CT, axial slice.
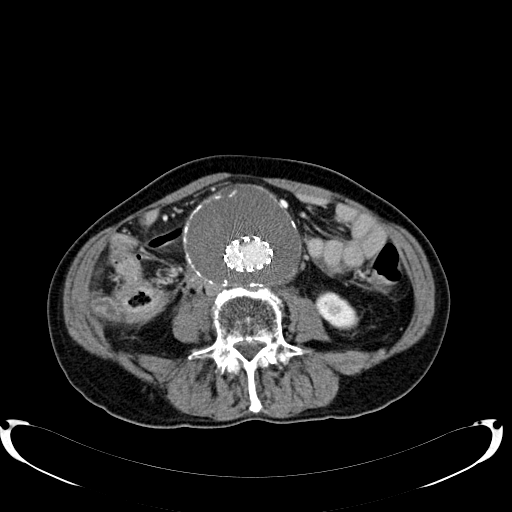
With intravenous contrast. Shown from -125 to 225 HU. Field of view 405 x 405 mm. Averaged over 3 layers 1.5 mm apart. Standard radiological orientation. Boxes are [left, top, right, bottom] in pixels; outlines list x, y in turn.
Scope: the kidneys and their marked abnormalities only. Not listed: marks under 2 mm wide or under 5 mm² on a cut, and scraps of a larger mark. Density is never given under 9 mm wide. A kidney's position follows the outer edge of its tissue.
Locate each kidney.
No right kidney on this image. The left renal parenchyma is at [315, 290, 360, 331], at the level of its lower third.
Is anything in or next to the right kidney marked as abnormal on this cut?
No.
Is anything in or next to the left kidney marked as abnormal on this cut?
None to list on this cut.